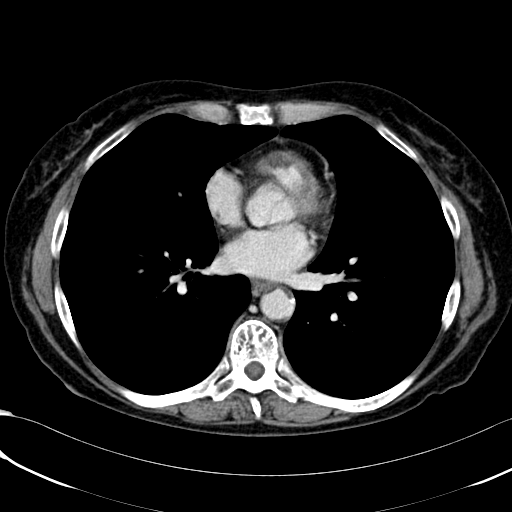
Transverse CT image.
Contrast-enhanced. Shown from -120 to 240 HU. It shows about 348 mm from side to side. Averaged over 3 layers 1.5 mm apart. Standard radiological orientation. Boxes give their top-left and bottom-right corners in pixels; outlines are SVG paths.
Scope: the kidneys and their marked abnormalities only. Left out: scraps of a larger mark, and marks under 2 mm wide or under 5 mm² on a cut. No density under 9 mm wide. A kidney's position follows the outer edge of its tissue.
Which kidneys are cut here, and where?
The slice lies above the level of the kidneys, by roughly 11 cm; no kidney tissue is cut.
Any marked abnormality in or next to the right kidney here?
No.
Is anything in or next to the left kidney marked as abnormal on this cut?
No.